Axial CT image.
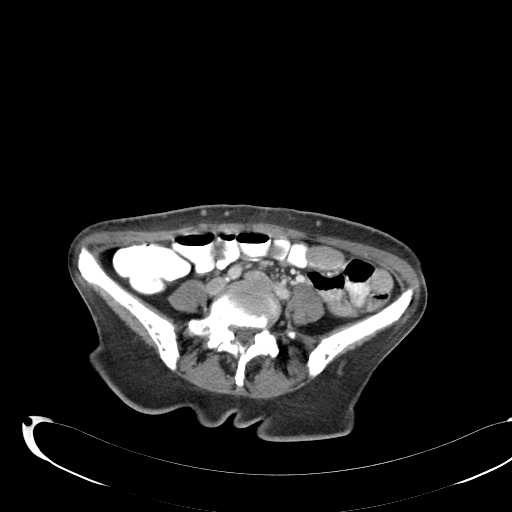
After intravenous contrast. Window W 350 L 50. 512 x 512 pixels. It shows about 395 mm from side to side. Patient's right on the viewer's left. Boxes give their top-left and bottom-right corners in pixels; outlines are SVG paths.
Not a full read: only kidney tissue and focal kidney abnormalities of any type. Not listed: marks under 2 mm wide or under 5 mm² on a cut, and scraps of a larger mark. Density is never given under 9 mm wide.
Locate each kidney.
No kidney is on this slice, which lies less than 3 cm below the level of the kidneys.
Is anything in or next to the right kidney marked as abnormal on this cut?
No.
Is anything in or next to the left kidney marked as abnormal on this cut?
No.